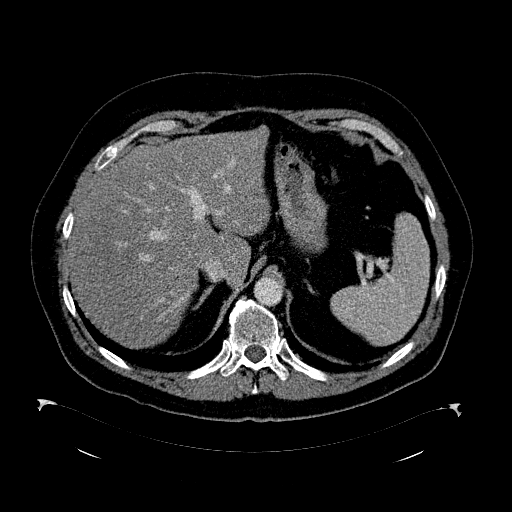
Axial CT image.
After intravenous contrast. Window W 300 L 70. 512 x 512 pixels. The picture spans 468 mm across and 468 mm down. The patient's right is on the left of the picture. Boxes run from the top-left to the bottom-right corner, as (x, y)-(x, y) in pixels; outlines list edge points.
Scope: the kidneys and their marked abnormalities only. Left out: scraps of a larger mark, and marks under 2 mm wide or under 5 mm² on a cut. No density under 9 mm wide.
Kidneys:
No kidney is on this slice, which lies less than 3 cm above the level of the kidneys.